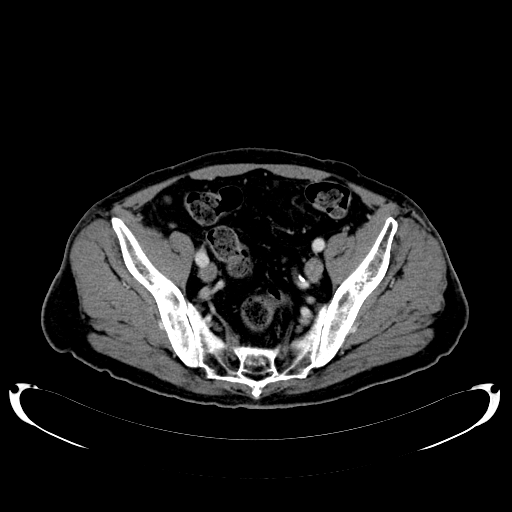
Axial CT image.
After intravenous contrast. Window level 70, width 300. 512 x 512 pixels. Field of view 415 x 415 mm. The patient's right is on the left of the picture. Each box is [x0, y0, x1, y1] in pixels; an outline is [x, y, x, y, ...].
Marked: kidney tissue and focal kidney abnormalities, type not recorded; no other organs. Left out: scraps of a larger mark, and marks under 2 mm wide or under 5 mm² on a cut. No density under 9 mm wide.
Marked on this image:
This slice is roughly 12 cm below the level of the kidneys and shows no kidney.